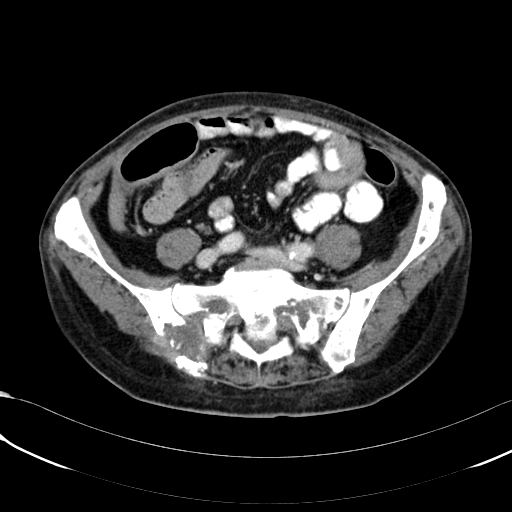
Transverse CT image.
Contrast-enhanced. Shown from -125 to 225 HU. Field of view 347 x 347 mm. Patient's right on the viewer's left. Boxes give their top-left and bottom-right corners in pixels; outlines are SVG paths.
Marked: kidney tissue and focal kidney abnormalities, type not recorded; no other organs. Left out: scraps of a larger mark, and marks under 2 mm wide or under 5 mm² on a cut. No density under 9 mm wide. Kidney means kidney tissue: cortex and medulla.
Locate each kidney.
No kidney is on this slice, which lies about 5 cm below the level of the kidneys.
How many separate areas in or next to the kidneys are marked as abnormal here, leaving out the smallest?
None.